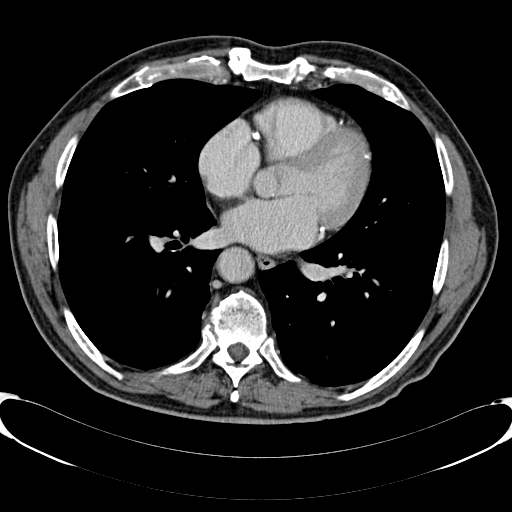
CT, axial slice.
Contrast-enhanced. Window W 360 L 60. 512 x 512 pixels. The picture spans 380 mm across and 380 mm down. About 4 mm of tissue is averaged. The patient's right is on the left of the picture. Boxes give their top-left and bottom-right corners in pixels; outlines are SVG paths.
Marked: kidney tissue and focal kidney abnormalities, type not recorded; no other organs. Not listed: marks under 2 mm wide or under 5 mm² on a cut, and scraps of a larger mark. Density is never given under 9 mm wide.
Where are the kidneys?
No kidney is on this slice, which lies about 11 cm above the level of the kidneys.
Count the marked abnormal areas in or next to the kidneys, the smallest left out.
None.